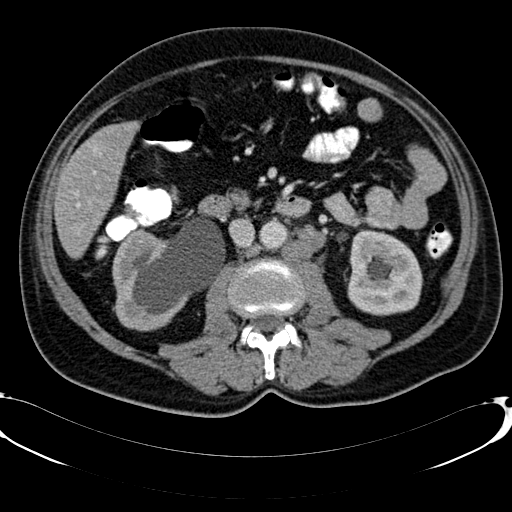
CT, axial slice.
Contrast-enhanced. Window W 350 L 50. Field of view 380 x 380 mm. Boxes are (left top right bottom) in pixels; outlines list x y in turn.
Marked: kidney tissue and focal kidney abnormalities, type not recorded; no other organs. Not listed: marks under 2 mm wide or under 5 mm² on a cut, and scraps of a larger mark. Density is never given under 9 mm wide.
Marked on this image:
Right kidney (111 228 189 331). The left renal parenchyma is at (346 228 425 317).
No focal abnormality is marked in either kidney on this image.